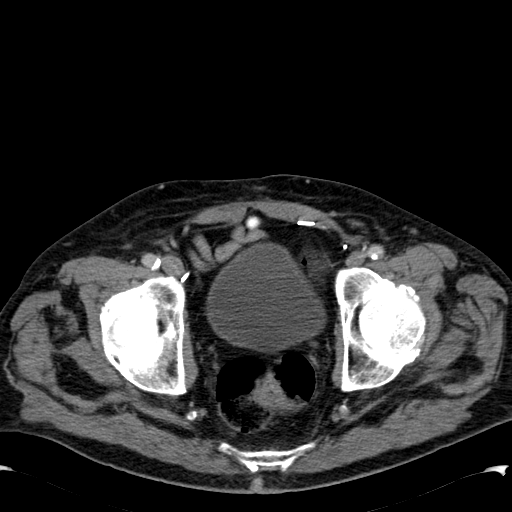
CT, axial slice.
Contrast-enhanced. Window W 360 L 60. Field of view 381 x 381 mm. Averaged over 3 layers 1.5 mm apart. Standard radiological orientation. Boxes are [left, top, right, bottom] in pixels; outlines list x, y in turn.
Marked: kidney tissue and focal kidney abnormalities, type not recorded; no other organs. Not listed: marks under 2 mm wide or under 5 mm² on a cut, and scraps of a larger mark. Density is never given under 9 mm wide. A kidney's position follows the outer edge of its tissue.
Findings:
This slice is roughly 17 cm below the level of the kidneys and shows no kidney.